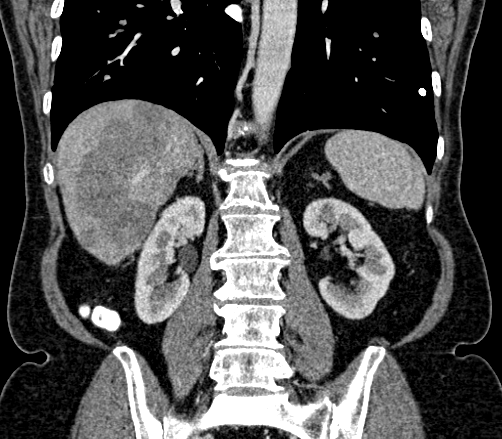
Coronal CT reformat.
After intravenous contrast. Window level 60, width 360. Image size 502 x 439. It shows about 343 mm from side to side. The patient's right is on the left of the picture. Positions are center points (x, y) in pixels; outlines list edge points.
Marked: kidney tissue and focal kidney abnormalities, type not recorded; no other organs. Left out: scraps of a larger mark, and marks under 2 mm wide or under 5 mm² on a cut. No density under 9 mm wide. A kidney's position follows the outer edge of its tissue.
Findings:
Right kidney tissue: outline (183, 197) (197, 197) (205, 204) (206, 224) (201, 235) (196, 235) (184, 227) (182, 227) (177, 231) (174, 241) (171, 245) (171, 246) (174, 249) (175, 259) (171, 261) (164, 281) (169, 283) (180, 275) (186, 274) (188, 275) (189, 280) (188, 291) (182, 302) (165, 320) (156, 324) (148, 325) (138, 318) (137, 308) (134, 300) (136, 287) (138, 284) (138, 267) (140, 264) (139, 257) (143, 245) (159, 219) (159, 214) (171, 204). Left kidney tissue: outline (323, 199) (340, 200) (352, 206) (363, 215) (379, 238) (385, 244) (391, 261) (394, 264) (395, 275) (385, 290) (383, 297) (376, 304) (375, 309) (367, 316) (361, 319) (347, 318) (335, 310) (319, 291) (319, 284) (321, 280) (327, 279) (328, 285) (332, 289) (338, 288) (340, 291) (353, 292) (355, 290) (354, 284) (365, 254) (364, 250) (355, 249) (352, 247) (349, 240) (341, 233) (341, 228) (338, 225) (330, 228) (325, 235) (320, 237) (312, 236) (309, 234) (302, 219) (305, 209) (311, 205) (315, 200).
No focal lesion is recorded in either kidney on this cut.